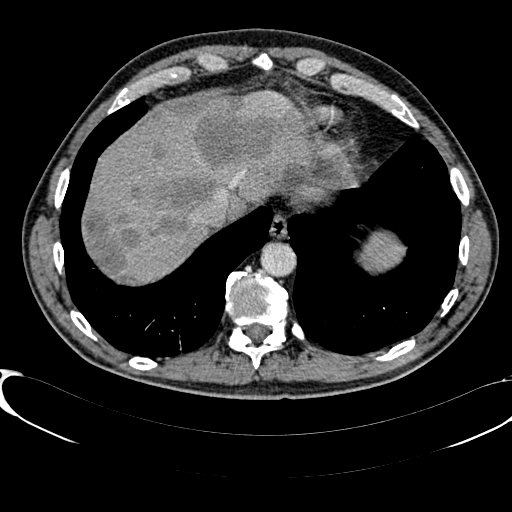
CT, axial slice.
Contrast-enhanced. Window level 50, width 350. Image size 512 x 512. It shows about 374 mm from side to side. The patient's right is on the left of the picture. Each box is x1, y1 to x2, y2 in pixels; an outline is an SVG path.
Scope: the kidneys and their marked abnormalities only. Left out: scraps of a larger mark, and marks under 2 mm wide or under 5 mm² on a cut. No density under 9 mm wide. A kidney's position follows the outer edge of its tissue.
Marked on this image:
This slice is about 4 cm above the level of the kidneys and shows no kidney.